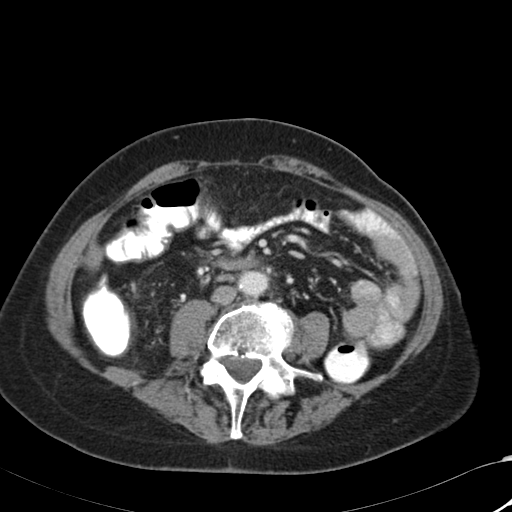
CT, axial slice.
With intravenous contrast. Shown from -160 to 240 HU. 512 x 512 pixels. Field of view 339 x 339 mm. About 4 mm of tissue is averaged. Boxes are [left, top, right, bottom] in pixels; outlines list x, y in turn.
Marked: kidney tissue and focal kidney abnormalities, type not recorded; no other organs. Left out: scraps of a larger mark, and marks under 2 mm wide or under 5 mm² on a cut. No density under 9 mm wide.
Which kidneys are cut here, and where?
The slice lies below the level of the kidney, by less than 3 cm; no kidney tissue is cut.
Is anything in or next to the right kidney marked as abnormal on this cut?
No.
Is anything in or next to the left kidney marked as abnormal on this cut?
No.